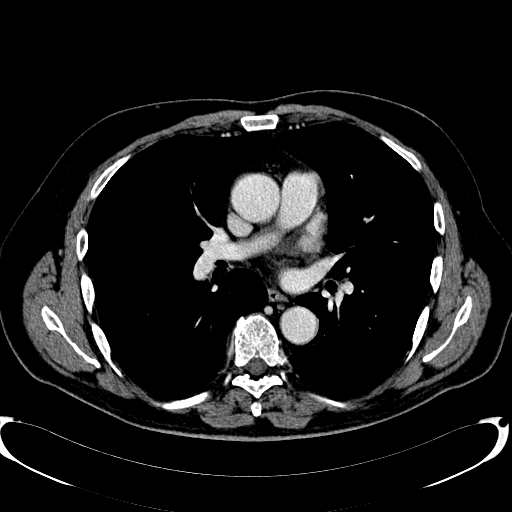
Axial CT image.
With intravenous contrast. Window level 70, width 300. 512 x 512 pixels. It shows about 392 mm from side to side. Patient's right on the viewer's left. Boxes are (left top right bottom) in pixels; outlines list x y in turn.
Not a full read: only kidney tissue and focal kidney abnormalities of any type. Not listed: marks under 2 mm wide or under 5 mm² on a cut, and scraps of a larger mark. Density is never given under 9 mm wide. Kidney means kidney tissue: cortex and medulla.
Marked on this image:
No kidney is on this slice, which lies about 14 cm above the level of the kidneys.